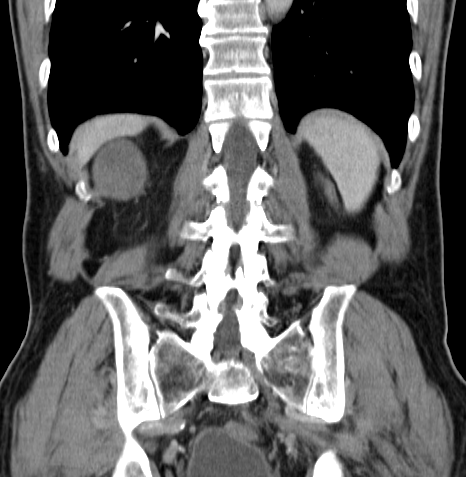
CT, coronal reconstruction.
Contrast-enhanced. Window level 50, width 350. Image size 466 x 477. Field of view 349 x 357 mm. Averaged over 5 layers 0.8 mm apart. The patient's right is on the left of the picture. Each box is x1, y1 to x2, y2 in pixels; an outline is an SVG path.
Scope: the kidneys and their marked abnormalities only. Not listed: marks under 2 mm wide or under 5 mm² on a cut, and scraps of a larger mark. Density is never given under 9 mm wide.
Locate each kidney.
On the right, this cut meets only the lesion; it joins the kidney tissue on other slices. The left kidney is not seen on this cut.
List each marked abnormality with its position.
The right kidney has a lesion of 47 by 40 mm, outline M116 136H124L126 137V140L133 144L139 151L140 157L143 159L146 169L142 190L124 199H117L114 197L107 196L96 185L93 178V166L96 158V149L105 141Z; mean about 30 HU.